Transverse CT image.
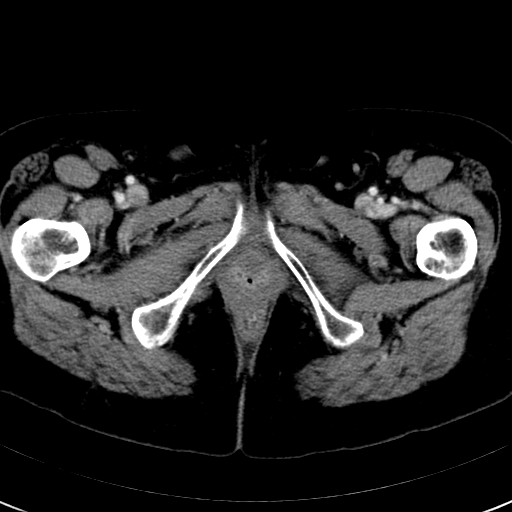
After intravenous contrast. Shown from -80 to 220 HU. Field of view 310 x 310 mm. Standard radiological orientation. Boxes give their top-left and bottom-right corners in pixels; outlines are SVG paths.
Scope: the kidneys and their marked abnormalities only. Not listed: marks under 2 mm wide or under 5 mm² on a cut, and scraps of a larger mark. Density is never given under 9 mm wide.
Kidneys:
This slice is roughly 24 cm below the level of the kidneys and shows no kidney.